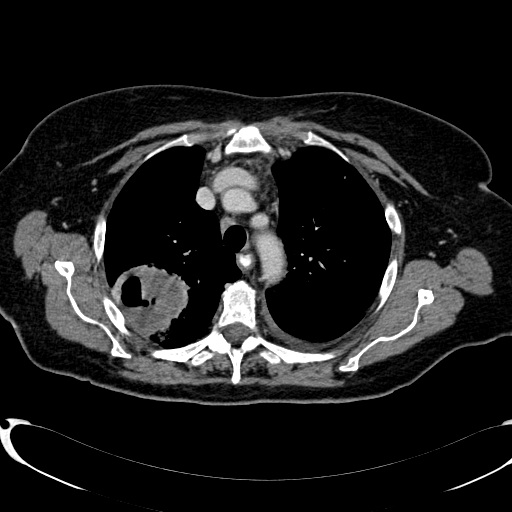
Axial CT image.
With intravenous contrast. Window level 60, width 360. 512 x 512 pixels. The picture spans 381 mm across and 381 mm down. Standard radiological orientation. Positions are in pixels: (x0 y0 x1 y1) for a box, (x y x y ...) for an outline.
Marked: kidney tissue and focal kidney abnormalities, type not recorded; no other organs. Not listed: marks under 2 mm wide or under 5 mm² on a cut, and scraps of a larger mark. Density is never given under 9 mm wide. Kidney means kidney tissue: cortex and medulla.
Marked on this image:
No kidney is on this slice, which lies roughly 19 cm above the level of the kidneys.